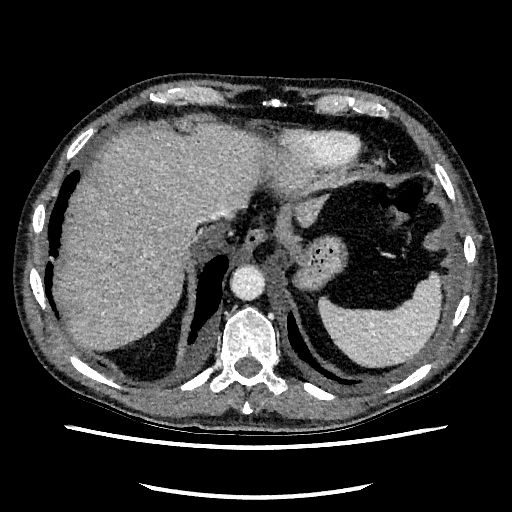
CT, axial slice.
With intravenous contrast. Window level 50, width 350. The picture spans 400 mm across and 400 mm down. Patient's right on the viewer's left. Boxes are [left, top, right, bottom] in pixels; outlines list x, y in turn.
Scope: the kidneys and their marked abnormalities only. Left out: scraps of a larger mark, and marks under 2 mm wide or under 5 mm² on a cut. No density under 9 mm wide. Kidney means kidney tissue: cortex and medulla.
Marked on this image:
No kidney is on this slice, which lies less than 3 cm above the level of the kidneys.